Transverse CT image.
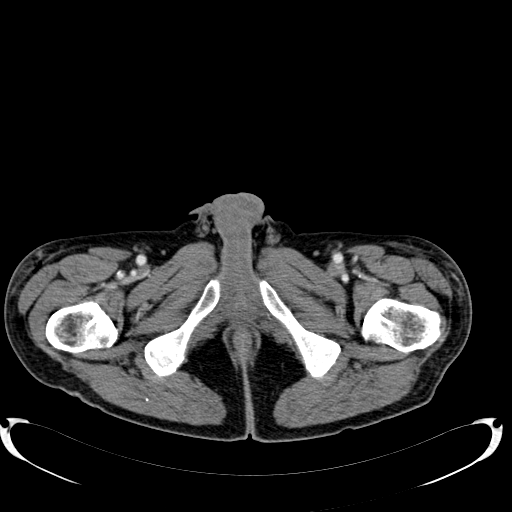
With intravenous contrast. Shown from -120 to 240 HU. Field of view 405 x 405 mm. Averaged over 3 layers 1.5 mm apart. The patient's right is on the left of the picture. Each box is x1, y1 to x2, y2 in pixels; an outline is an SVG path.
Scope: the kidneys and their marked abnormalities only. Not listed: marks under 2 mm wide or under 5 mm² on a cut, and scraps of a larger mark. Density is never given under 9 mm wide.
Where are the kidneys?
The slice lies below the level of the kidney, by about 21 cm; no kidney tissue is cut.
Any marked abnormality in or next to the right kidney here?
No.
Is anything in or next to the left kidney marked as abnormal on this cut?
No.